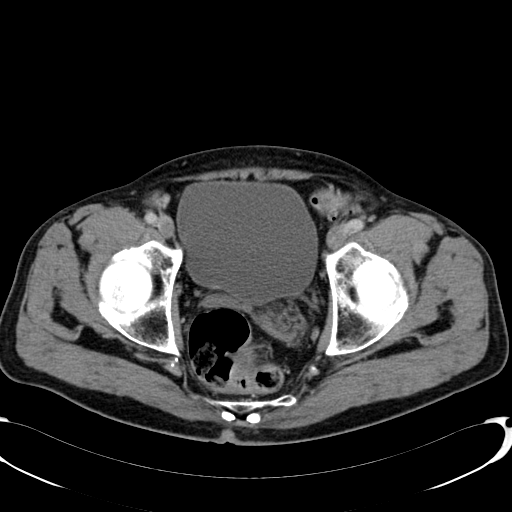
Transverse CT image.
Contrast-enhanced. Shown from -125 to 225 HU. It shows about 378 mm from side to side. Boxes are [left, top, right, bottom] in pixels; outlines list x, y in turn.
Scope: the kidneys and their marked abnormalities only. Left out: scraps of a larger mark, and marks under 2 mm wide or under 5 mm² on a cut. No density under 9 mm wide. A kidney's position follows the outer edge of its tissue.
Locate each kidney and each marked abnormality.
This slice is roughly 12 cm below the level of the kidneys and shows no kidney.